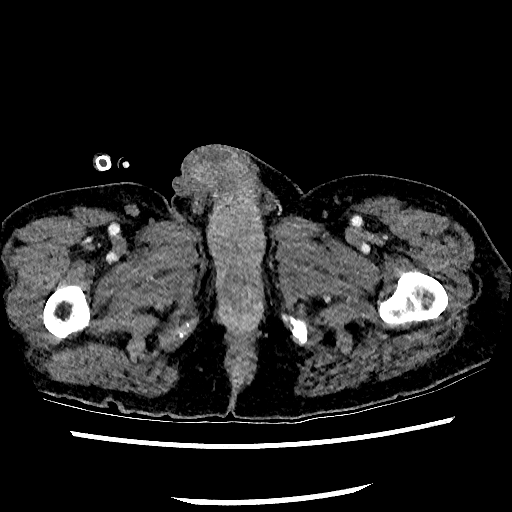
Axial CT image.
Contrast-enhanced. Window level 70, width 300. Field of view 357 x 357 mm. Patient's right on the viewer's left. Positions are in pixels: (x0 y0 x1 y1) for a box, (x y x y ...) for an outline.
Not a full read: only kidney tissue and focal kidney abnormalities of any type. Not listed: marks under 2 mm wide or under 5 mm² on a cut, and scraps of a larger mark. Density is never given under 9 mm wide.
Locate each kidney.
The slice lies below the level of the kidneys, by roughly 18 cm; no kidney tissue is cut.
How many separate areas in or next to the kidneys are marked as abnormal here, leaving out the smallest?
None.